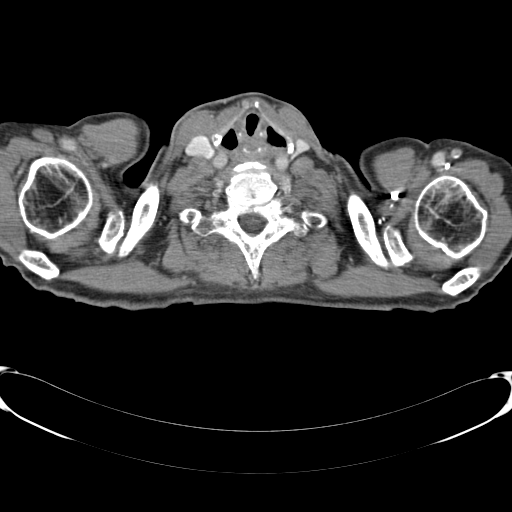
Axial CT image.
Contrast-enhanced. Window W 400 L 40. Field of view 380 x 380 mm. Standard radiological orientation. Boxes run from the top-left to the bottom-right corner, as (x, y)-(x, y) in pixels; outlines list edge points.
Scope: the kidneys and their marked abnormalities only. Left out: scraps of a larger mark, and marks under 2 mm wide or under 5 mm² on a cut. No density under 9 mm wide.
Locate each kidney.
No kidney is on this slice, which lies roughly 28 cm above the level of the kidneys.
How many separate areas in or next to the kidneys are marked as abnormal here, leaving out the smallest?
None.